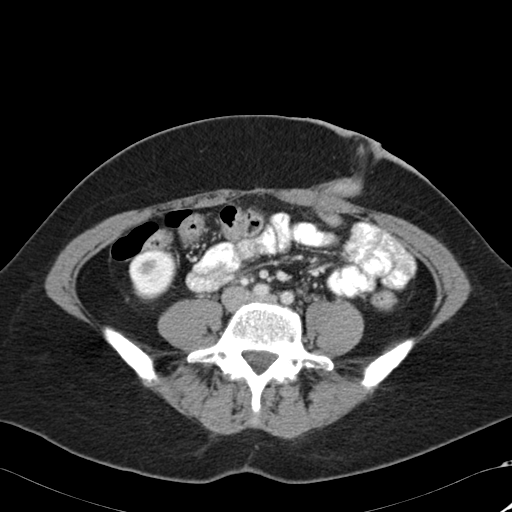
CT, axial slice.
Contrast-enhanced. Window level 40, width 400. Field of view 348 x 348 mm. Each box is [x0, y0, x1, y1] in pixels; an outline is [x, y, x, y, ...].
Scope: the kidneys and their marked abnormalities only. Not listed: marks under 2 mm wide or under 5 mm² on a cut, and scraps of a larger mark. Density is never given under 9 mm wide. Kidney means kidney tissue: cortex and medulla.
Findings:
Right kidney tissue: outline [146, 252, 162, 252, 171, 257, 174, 262, 174, 272, 171, 282, 161, 293, 151, 297, 142, 296, 137, 292, 130, 275, 132, 262, 139, 255], at the level of its lower pole. No left kidney on this image.
No focal abnormality is marked in the right kidney on this image.